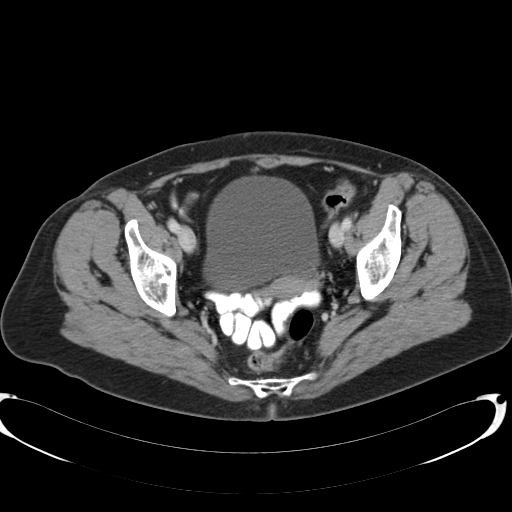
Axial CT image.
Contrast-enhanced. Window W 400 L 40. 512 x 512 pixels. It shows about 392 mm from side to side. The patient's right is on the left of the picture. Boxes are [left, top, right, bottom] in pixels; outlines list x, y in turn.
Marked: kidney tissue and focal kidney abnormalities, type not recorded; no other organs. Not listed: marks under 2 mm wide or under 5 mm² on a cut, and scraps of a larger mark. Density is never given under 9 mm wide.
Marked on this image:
No kidney is on this slice, which lies roughly 13 cm below the level of the kidneys.